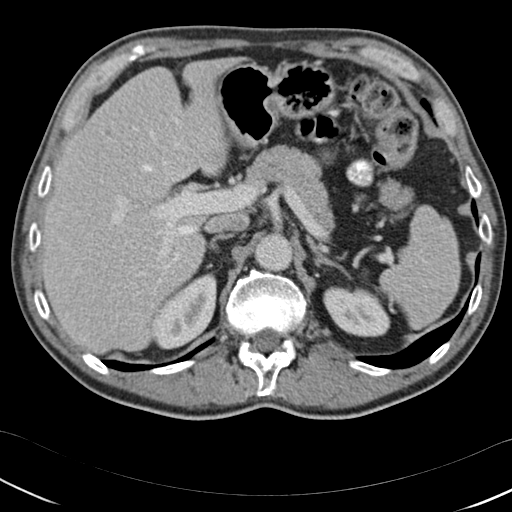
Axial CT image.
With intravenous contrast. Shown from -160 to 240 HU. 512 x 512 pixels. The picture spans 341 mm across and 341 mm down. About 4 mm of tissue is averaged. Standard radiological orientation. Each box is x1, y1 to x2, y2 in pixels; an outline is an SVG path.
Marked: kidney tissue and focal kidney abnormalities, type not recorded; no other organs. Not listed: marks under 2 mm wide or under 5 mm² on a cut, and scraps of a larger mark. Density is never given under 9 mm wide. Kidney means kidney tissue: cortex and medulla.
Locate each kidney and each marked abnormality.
Right kidney x1=151 y1=273 x2=219 y2=350, cut through its upper third. Left kidney x1=322 y1=286 x2=391 y2=338; the slice crosses its upper third.
No focal abnormality is marked in either kidney on this image.